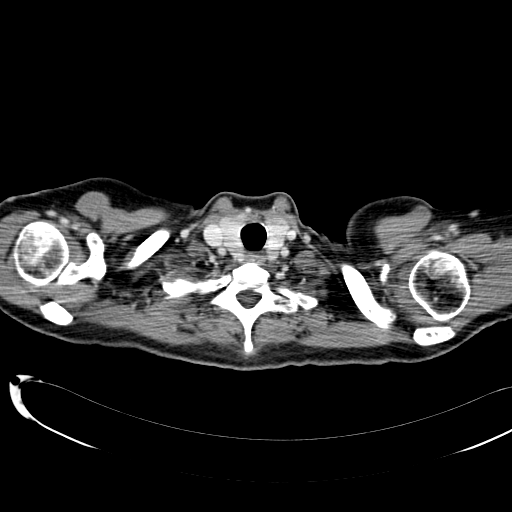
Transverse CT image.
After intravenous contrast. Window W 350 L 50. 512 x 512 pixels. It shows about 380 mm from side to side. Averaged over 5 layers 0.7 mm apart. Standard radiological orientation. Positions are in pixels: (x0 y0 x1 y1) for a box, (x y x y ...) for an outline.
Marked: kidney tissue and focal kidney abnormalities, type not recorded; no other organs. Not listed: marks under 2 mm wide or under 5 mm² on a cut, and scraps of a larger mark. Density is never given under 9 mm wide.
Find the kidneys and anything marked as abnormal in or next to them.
No kidney is on this slice, which lies about 25 cm above the level of the kidneys.